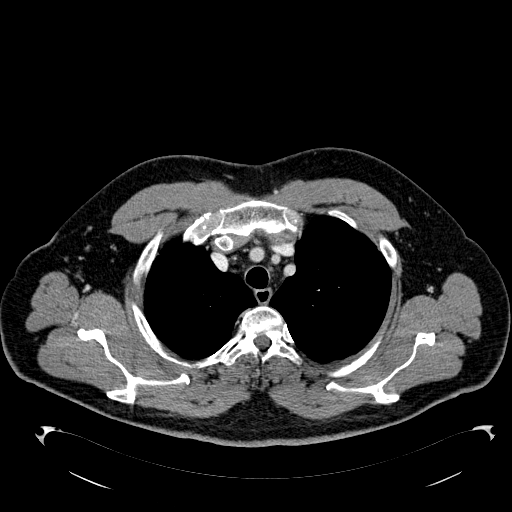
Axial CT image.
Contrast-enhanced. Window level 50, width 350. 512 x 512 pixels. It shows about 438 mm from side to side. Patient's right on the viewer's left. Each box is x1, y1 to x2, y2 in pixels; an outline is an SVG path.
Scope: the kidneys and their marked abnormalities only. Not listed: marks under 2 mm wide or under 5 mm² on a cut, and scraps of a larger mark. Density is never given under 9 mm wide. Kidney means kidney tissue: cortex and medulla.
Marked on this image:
This slice is roughly 24 cm above the level of the kidneys and shows no kidney.